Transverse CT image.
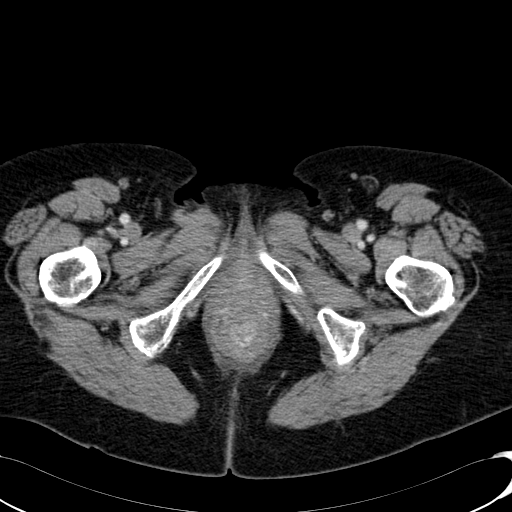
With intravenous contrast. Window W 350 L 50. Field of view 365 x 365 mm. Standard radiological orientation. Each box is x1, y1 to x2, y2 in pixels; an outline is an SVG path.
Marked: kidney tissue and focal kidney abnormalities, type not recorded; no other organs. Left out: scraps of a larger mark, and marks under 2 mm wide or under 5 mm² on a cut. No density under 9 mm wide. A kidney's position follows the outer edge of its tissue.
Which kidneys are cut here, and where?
The slice lies below the level of the kidneys, by about 18 cm; no kidney tissue is cut.
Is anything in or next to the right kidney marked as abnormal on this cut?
No.
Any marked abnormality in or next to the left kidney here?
No.